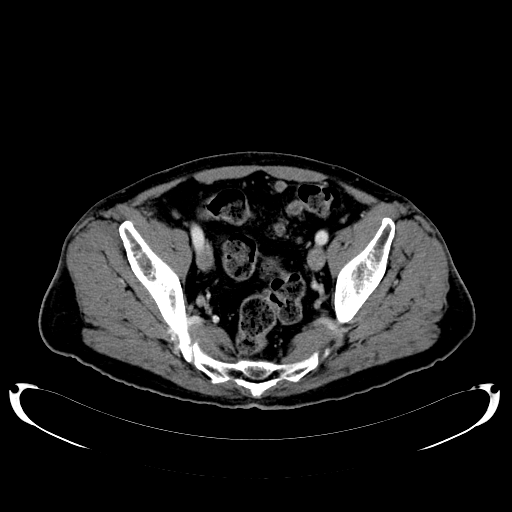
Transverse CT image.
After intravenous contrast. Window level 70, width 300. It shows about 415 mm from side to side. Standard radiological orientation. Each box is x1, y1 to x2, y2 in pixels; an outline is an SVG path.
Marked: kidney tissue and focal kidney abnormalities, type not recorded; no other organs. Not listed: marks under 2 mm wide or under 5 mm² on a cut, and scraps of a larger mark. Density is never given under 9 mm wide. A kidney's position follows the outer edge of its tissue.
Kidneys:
This slice is roughly 13 cm below the level of the kidneys and shows no kidney.